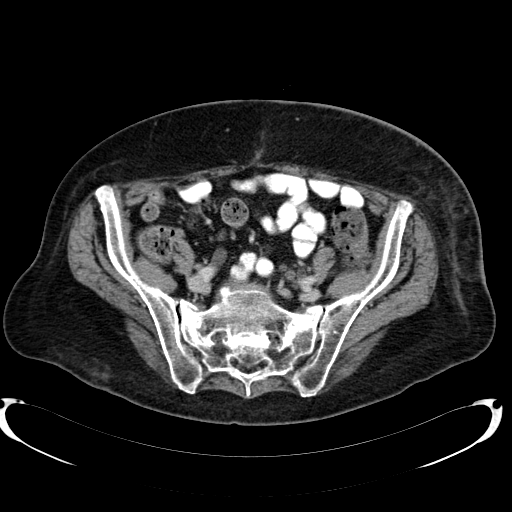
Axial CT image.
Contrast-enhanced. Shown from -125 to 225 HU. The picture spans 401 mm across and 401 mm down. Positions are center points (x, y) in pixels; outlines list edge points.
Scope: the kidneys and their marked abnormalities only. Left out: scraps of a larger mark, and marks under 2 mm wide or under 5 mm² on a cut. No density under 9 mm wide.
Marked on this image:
No kidney is on this slice, which lies about 6 cm below the level of the kidneys.